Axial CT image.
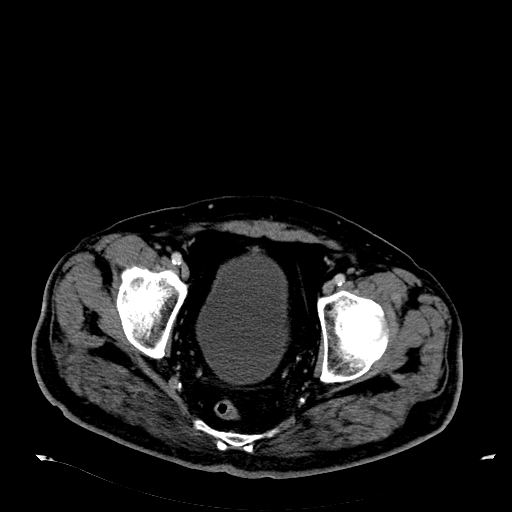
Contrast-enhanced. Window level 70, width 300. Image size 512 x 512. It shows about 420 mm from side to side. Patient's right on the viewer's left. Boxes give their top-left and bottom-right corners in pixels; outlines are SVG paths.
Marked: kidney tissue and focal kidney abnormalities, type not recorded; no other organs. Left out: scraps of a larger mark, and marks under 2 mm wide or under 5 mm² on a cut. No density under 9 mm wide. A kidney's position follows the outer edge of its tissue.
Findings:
No kidney is on this slice, which lies about 17 cm below the level of the kidneys.